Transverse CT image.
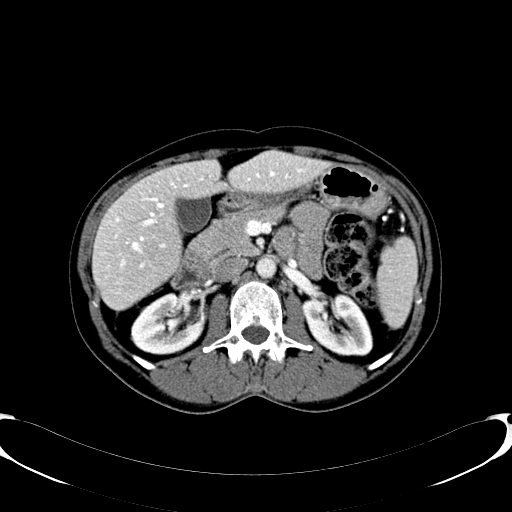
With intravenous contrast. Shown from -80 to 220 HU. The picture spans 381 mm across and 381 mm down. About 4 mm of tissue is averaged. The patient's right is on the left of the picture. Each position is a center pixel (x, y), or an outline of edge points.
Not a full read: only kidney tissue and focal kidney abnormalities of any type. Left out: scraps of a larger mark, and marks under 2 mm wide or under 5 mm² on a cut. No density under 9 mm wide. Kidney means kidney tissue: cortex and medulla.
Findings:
Right kidney tissue: outline (169, 294) (176, 294) (179, 298) (179, 304) (175, 312) (166, 318) (165, 322) (167, 329) (171, 332) (177, 332) (185, 327) (191, 327) (197, 322) (202, 322) (203, 325) (201, 333) (194, 342) (176, 352) (167, 354) (153, 354) (146, 352) (134, 344) (131, 339) (131, 326) (135, 323) (139, 315) (149, 305) (164, 297) (164, 295); the slice crosses its interpolar region. Left kidney tissue: outline (339, 296) (347, 296) (351, 298) (359, 306) (364, 316) (366, 317) (372, 336) (372, 349) (370, 353) (368, 353) (367, 355) (340, 355) (339, 353) (333, 352) (330, 349) (325, 348) (323, 345) (318, 343) (314, 339) (312, 333) (310, 332) (309, 326) (306, 323) (304, 312) (304, 302) (309, 300) (321, 302) (324, 322) (324, 323) (327, 320) (334, 331) (337, 333) (343, 333) (345, 331) (347, 326) (340, 318) (337, 318) (333, 312) (333, 298) (335, 299).
No focal abnormality is marked in either kidney on this image.